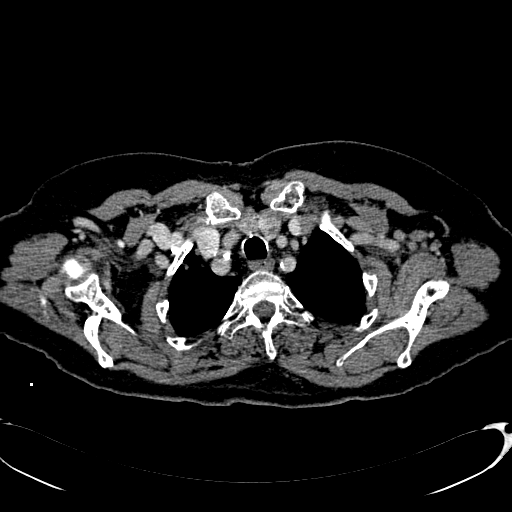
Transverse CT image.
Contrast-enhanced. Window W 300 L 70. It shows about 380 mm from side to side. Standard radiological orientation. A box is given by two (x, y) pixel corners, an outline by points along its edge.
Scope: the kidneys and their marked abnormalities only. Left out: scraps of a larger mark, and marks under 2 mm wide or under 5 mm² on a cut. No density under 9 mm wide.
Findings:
The slice lies above the level of the kidneys, by about 24 cm; no kidney tissue is cut.